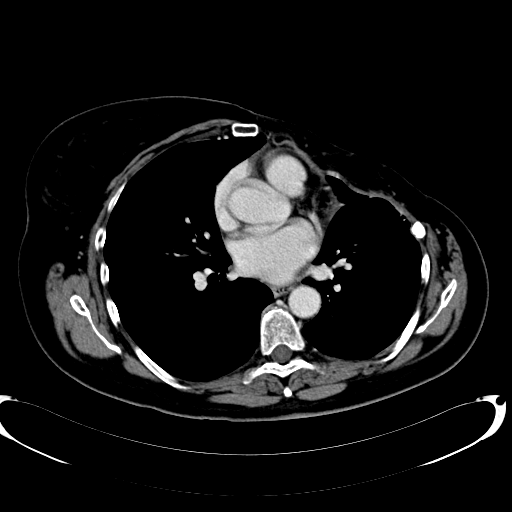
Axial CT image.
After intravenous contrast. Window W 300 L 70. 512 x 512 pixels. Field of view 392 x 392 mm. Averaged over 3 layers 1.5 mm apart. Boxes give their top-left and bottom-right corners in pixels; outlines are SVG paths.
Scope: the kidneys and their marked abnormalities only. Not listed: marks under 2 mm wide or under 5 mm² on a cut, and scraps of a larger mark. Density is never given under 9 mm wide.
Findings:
No kidney is on this slice, which lies roughly 12 cm above the level of the kidneys.